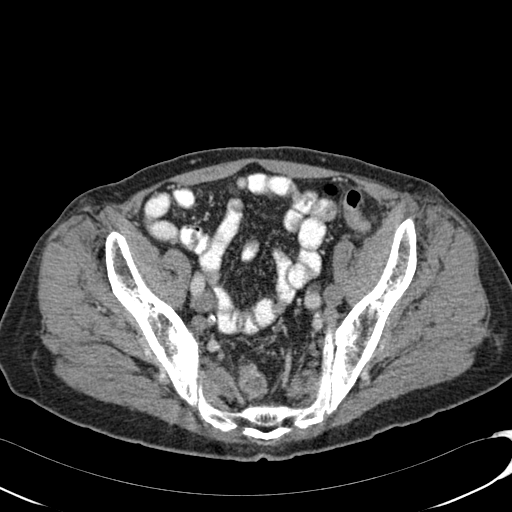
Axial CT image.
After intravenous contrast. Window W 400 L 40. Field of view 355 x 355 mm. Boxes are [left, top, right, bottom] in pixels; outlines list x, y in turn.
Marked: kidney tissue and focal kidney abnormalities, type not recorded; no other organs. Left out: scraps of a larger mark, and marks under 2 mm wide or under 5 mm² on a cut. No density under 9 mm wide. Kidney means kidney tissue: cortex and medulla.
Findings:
The slice lies below the level of the kidneys, by about 10 cm; no kidney tissue is cut.